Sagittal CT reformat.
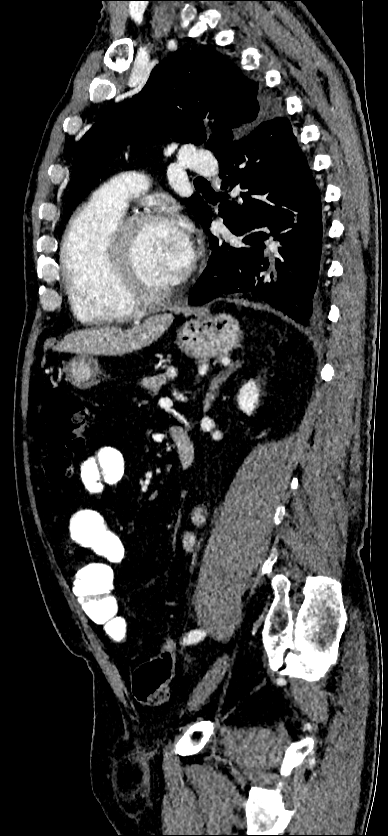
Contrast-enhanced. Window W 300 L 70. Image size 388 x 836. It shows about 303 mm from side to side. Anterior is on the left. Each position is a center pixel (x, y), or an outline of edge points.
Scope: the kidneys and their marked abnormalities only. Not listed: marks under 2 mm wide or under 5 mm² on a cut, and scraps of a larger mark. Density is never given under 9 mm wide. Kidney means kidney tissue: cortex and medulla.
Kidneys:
Left kidney tissue: outline (249, 380) (255, 381) (260, 387) (260, 401) (258, 403) (257, 409) (254, 412) (254, 414) (251, 416) (248, 416) (245, 412) (242, 411) (239, 408) (237, 401) (237, 395) (239, 389) (242, 387) (242, 385) (244, 383) (246, 383).
The left kidney shows no marked lesion here.